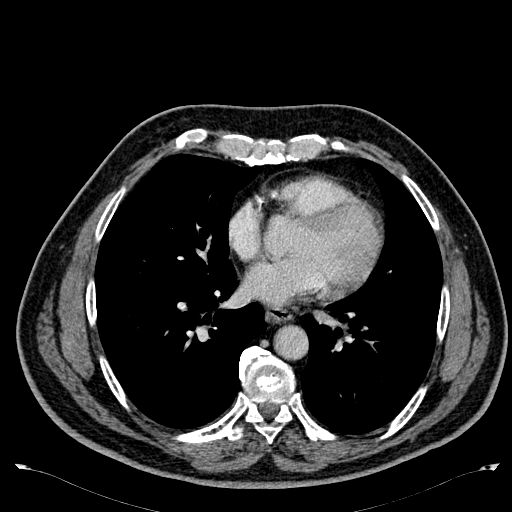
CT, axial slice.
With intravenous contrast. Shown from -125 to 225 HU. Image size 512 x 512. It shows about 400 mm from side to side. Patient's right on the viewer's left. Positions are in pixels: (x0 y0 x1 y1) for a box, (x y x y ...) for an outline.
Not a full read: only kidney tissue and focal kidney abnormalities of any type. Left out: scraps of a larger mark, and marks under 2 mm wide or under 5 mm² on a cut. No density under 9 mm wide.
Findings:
The slice lies above the level of the kidneys, by about 10 cm; no kidney tissue is cut.